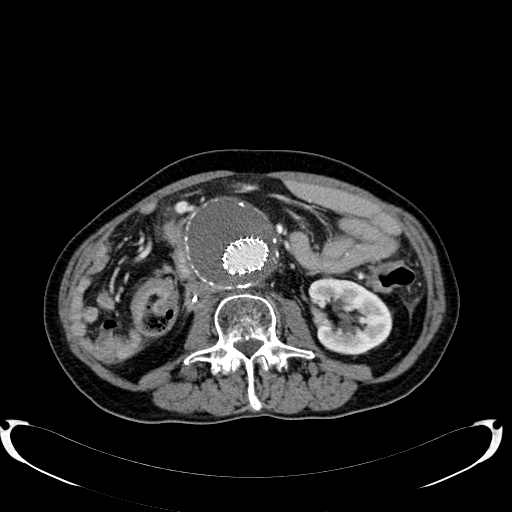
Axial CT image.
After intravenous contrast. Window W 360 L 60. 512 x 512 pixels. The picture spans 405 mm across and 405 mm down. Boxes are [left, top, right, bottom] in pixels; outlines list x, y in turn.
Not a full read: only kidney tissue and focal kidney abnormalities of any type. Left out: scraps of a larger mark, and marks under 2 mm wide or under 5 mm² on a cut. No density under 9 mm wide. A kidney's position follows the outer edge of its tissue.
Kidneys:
The right renal fossa holds no kidney. Left kidney tissue: [307, 277, 394, 356].
The left kidney shows no marked focal lesion here.